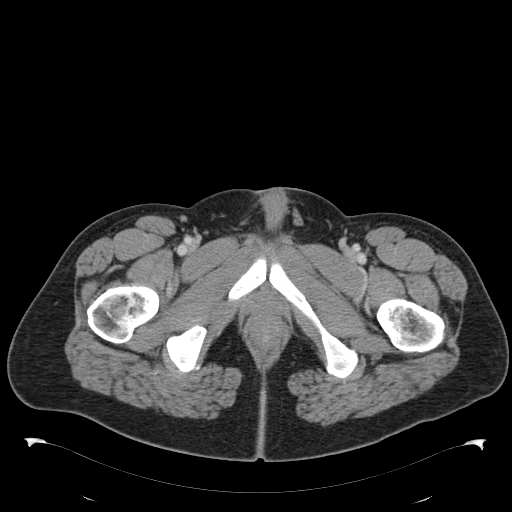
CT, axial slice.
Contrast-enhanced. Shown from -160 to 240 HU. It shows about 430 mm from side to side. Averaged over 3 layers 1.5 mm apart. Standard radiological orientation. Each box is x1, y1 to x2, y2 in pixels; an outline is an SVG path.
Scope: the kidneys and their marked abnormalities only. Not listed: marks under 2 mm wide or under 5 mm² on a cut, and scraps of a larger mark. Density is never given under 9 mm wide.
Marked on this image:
The slice lies below the level of the kidneys, by about 25 cm; no kidney tissue is cut.